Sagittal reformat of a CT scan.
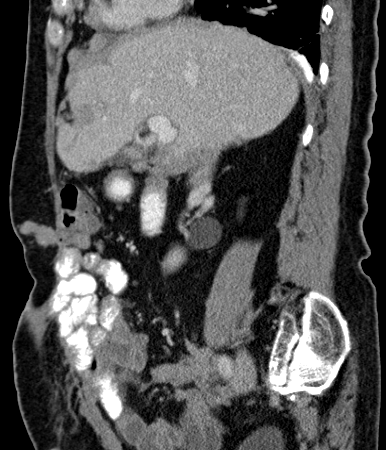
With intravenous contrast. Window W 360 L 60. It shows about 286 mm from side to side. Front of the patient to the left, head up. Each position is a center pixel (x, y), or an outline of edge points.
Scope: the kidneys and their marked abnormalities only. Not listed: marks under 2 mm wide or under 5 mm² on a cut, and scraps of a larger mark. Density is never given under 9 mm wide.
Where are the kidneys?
Right kidney tissue: outline (173, 248) (177, 248) (183, 252) (183, 261) (176, 267) (175, 270) (169, 272) (167, 271) (166, 260) (169, 255) (169, 252).
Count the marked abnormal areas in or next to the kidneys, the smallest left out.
None.
No focal abnormality is marked in the right kidney on this image.